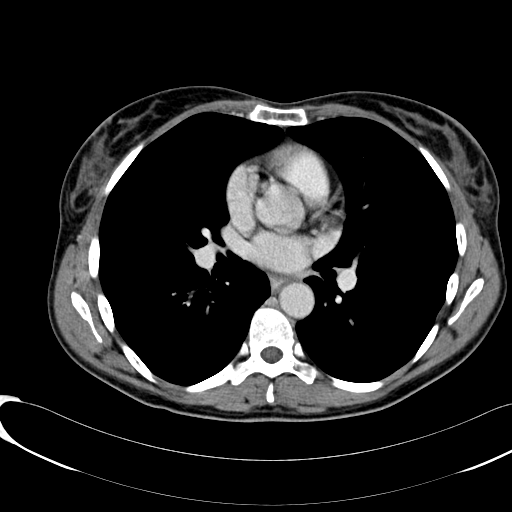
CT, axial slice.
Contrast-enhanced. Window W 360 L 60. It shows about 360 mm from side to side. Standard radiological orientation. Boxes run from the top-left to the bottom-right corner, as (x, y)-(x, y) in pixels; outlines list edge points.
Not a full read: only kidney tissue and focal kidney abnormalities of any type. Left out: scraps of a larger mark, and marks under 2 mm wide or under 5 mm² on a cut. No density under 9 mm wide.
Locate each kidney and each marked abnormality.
This slice is roughly 10 cm above the level of the kidneys and shows no kidney.